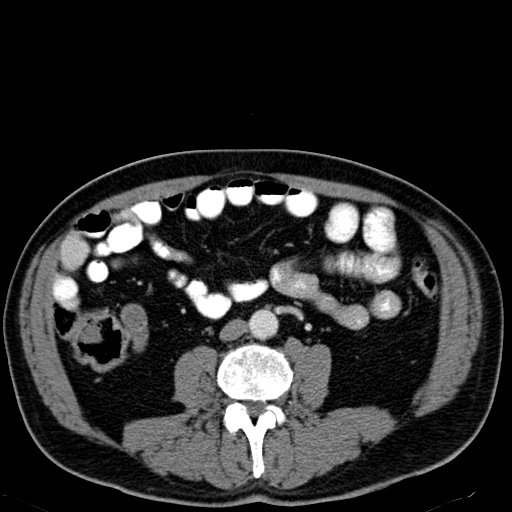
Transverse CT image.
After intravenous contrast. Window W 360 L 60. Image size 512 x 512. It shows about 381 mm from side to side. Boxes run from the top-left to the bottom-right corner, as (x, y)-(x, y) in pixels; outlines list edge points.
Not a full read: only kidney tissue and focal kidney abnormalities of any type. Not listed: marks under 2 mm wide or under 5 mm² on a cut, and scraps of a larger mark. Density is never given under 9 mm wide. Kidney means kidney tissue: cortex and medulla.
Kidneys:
No kidney is on this slice, which lies less than 3 cm below the level of the kidneys.